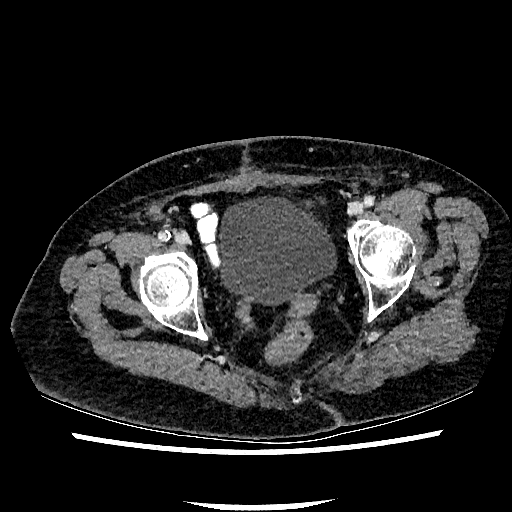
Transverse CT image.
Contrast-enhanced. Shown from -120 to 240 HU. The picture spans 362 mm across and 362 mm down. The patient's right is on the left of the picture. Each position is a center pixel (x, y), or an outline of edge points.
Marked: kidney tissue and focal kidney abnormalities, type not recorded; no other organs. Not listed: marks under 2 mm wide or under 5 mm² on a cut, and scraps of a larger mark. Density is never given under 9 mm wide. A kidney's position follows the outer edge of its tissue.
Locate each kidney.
The slice lies below the level of the kidneys, by roughly 14 cm; no kidney tissue is cut.
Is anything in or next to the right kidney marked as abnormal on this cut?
No.
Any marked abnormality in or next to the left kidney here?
No.